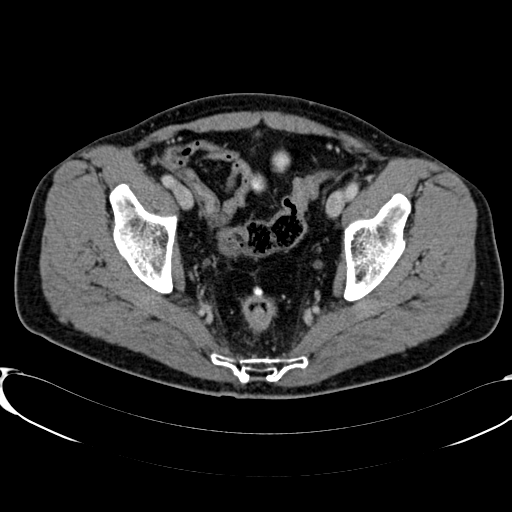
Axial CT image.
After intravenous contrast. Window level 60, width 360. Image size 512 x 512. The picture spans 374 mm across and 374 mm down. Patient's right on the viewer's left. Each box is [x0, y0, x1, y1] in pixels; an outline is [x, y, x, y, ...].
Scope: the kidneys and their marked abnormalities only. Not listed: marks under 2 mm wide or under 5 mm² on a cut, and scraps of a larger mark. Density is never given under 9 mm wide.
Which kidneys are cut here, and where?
No kidney is on this slice, which lies roughly 15 cm below the level of the kidneys.
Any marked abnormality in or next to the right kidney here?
No.
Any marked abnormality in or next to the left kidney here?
No.